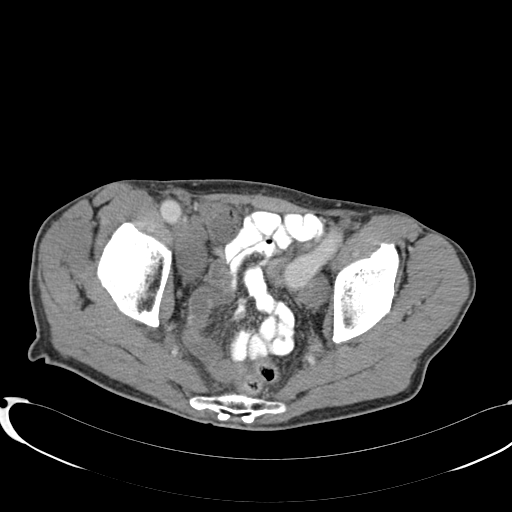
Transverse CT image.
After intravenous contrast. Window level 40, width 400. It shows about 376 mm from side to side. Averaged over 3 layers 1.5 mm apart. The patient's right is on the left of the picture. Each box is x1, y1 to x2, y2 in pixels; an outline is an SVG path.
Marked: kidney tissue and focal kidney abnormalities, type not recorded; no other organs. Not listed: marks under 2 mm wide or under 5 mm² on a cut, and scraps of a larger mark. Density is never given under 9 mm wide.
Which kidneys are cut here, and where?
The slice lies below the level of the kidneys, by roughly 15 cm; no kidney tissue is cut.
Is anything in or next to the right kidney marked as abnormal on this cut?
No.
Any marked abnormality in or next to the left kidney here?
No.